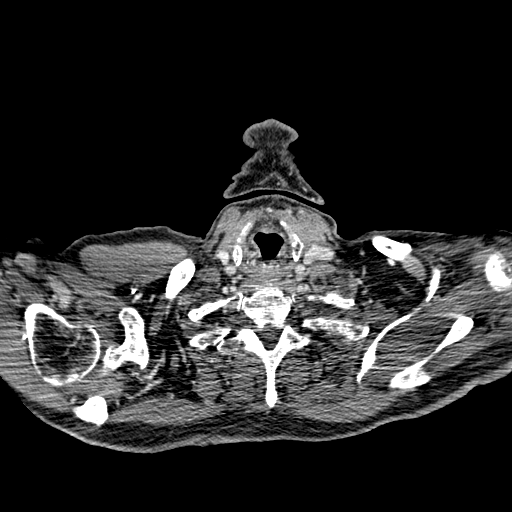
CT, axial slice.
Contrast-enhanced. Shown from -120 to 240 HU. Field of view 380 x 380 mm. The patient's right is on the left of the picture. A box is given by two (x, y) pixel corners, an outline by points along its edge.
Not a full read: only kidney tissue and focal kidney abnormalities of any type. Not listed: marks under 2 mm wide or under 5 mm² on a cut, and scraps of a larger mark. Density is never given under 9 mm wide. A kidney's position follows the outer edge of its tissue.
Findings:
The slice lies above the level of the kidney, by roughly 27 cm; no kidney tissue is cut.